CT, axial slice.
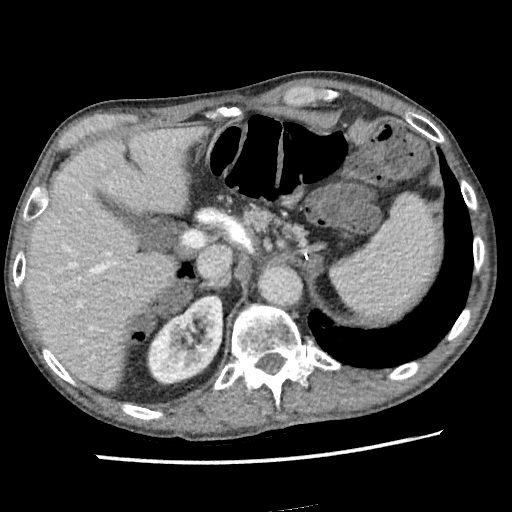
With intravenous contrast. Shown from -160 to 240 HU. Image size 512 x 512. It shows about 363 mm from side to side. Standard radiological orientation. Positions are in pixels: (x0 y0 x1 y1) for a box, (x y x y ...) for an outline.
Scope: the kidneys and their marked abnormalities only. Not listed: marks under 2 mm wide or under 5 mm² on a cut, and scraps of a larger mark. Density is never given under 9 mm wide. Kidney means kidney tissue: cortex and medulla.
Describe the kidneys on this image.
Right kidney tissue: outline (207 296 216 296 219 298 222 302 223 307 222 340 219 348 217 349 216 354 214 355 213 360 210 362 210 364 207 366 205 370 201 371 199 374 194 375 193 377 183 379 182 381 173 382 172 384 162 384 152 375 150 365 148 364 148 357 150 356 152 343 157 338 159 331 163 329 166 324 175 317 184 315 193 303). No left kidney on this image.
No focal abnormality is marked in the right kidney on this image.